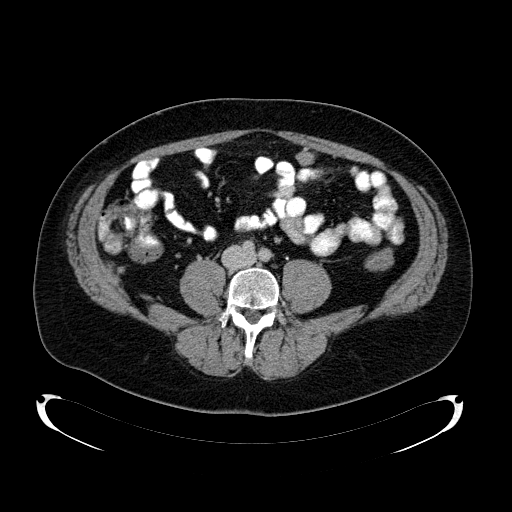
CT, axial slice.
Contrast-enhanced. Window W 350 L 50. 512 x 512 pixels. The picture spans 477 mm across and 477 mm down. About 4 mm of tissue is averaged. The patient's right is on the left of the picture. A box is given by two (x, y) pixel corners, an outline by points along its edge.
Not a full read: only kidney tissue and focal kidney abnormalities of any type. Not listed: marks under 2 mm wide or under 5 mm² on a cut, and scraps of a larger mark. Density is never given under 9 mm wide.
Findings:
The slice lies below the level of the kidneys, by about 4 cm; no kidney tissue is cut.